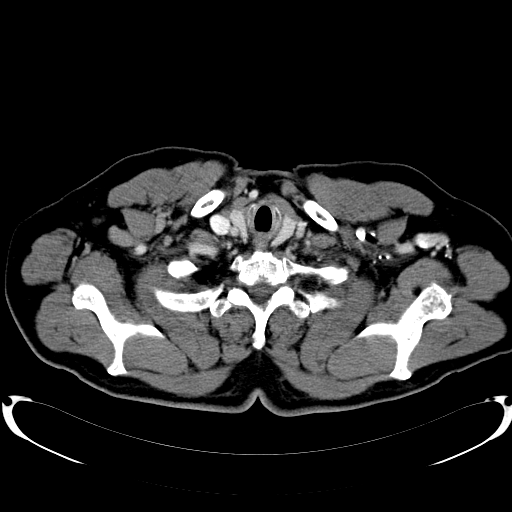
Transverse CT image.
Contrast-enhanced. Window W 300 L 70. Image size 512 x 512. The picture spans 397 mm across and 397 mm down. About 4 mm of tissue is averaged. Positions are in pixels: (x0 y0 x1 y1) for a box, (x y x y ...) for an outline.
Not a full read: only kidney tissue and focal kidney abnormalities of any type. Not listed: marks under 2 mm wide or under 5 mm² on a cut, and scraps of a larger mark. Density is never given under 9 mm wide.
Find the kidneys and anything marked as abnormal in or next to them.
No kidney is on this slice, which lies about 27 cm above the level of the kidneys.